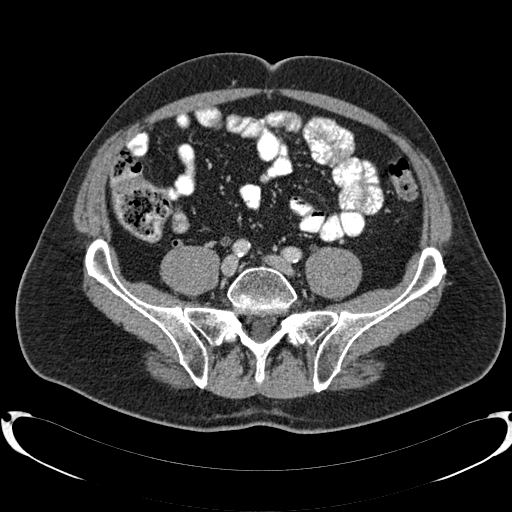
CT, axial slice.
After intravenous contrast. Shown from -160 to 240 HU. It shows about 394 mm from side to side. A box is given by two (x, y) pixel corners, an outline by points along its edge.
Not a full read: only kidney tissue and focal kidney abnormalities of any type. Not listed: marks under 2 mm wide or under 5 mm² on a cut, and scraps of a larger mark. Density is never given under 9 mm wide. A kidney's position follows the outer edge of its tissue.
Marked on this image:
The slice lies below the level of the kidneys, by about 6 cm; no kidney tissue is cut.